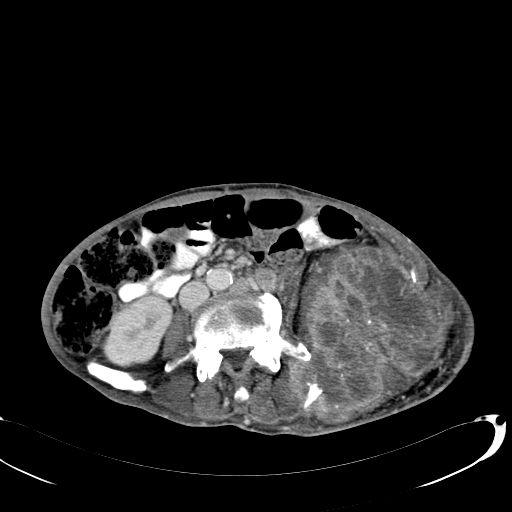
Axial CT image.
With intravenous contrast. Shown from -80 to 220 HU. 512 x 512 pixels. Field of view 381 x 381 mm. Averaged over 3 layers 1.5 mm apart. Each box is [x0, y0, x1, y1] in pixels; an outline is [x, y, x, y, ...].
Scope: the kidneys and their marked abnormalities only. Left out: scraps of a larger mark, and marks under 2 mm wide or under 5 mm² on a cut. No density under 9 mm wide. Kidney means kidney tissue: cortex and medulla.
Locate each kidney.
The right renal parenchyma is at [102, 294, 175, 368]; the slice crosses its lower pole. The left kidney is not seen on this cut.
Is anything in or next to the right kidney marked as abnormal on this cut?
No. No abnormality is recorded in the right kidney on this cut.
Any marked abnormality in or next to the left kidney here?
No.